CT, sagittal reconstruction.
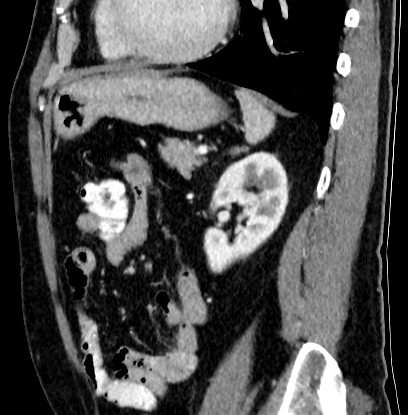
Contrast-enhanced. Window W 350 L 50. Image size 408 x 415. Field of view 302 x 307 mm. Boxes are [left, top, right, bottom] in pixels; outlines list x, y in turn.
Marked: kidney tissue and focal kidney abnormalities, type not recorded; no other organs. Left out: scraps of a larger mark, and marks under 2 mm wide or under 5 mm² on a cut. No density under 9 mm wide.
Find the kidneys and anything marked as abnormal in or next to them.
Left kidney tissue: [202, 149, 290, 274].
No abnormality is recorded in the left kidney on this cut.